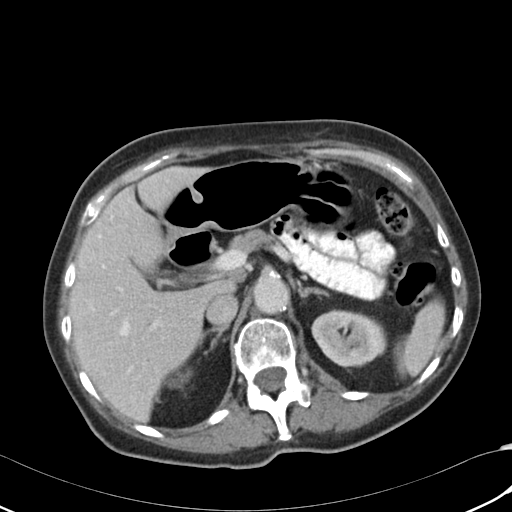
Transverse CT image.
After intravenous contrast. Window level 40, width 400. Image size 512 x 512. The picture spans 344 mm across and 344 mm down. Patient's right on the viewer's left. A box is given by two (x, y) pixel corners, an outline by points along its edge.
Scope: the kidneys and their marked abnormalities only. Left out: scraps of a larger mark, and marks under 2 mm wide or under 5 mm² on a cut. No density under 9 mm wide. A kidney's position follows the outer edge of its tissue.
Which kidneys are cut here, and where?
No right kidney tissue is outlined on this cut, only the focal lesion. Left kidney tissue: outline (332, 311) (344, 311) (345, 313) (357, 314) (358, 316) (366, 317) (367, 319) (377, 323) (383, 330) (384, 350) (375, 359) (370, 360) (369, 362) (364, 363) (363, 365) (341, 366) (330, 360) (323, 353) (320, 346) (314, 339) (312, 334) (312, 325) (314, 321) (318, 319) (320, 316) (322, 316) (323, 314) (331, 313), cut through its upper third.
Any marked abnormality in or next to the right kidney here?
Yes. Focal lesion of the right kidney, 10 by 8 mm, at (166, 377)-(182, 390).
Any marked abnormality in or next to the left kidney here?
None to list on this cut.